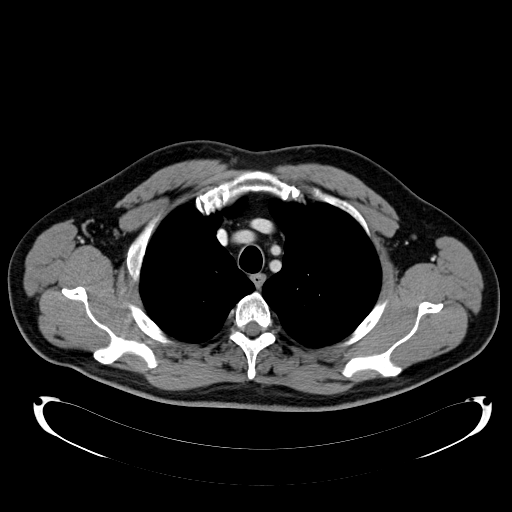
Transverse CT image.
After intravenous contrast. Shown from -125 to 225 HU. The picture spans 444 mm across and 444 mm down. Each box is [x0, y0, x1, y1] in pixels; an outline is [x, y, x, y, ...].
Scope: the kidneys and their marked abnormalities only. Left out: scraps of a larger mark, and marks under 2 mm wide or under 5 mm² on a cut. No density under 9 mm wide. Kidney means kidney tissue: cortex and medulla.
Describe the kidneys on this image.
The slice lies above the level of the kidneys, by roughly 25 cm; no kidney tissue is cut.